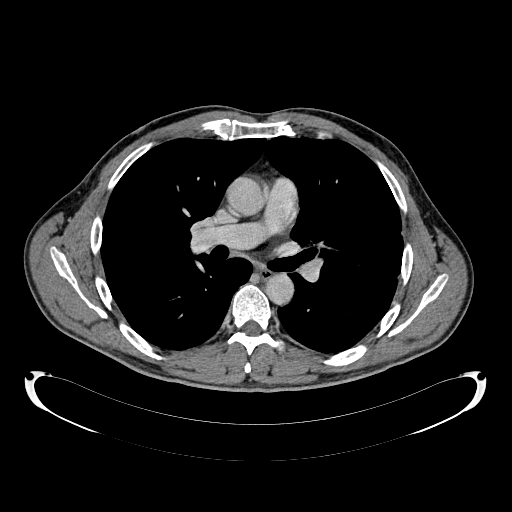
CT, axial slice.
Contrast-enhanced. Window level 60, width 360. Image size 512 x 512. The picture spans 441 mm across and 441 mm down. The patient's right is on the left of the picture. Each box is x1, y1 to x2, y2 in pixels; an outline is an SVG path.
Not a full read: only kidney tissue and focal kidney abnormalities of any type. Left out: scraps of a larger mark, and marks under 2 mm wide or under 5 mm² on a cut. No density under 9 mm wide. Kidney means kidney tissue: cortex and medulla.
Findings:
The slice lies above the level of the kidneys, by about 16 cm; no kidney tissue is cut.